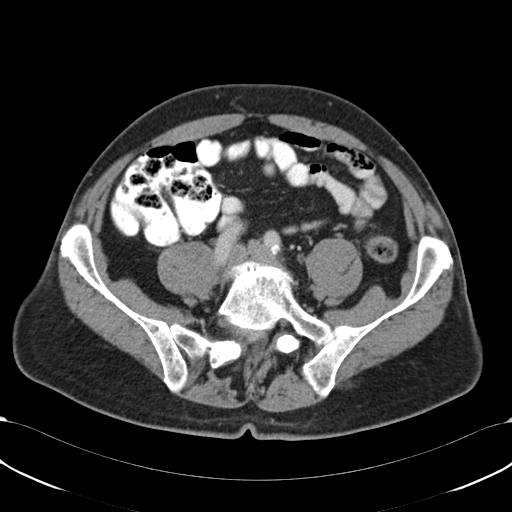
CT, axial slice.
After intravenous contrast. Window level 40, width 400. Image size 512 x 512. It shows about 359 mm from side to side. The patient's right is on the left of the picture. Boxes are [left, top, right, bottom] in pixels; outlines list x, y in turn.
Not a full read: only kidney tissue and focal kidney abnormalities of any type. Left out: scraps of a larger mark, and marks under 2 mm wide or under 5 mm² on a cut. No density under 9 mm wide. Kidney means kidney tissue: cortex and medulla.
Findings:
No kidney is on this slice, which lies about 5 cm below the level of the kidneys.